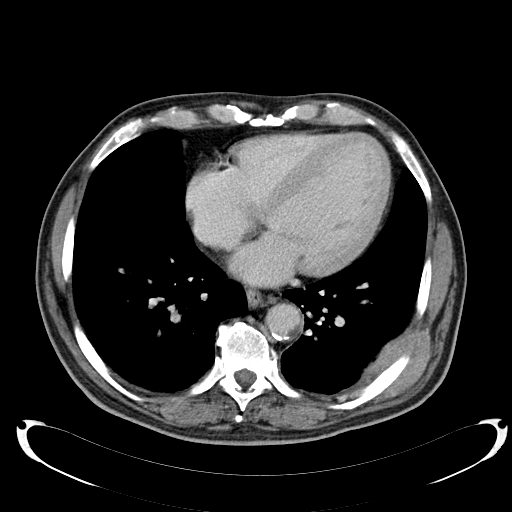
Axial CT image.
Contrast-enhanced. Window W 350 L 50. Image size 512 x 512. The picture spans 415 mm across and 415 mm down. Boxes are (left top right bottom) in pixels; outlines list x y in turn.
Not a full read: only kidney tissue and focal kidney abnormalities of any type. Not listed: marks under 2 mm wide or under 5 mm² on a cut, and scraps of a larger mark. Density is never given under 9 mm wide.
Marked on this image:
This slice is about 12 cm above the level of the kidneys and shows no kidney.